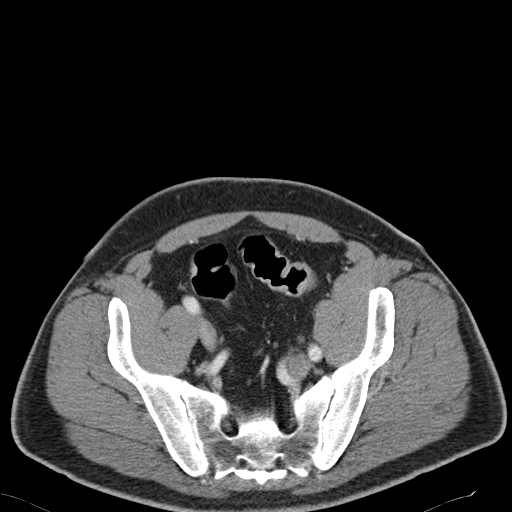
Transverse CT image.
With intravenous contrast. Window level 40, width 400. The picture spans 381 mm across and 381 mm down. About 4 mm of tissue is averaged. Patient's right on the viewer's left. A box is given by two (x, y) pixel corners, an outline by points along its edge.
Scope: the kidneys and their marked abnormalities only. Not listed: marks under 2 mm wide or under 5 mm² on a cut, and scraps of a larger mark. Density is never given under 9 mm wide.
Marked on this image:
This slice is about 12 cm below the level of the kidneys and shows no kidney.